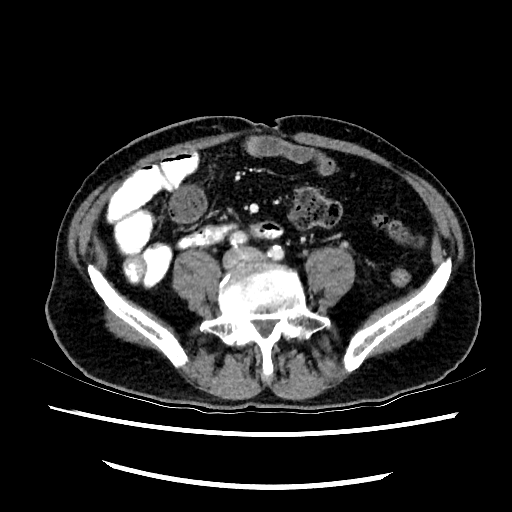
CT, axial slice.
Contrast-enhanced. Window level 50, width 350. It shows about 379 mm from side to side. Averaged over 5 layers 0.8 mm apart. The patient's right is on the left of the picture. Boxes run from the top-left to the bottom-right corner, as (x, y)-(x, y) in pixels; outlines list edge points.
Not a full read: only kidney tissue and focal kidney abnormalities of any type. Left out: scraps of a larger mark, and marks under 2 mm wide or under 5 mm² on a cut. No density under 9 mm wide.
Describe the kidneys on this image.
No kidney is on this slice, which lies roughly 5 cm below the level of the kidneys.